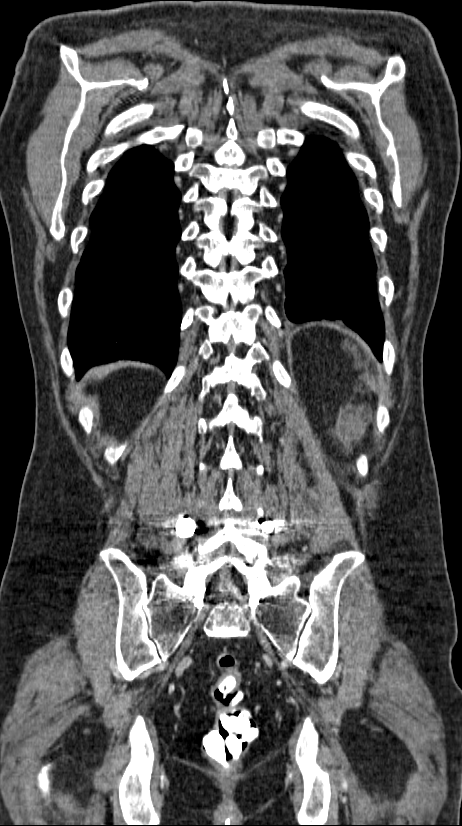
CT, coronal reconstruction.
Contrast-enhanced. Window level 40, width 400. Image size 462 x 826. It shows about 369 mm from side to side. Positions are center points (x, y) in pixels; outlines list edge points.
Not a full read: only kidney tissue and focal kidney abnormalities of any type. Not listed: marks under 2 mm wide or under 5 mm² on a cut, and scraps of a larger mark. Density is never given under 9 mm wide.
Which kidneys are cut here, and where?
No right kidney on this image. No left kidney tissue is outlined on this cut, only the focal lesion.
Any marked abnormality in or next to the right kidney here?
No.
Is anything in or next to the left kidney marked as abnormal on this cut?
Yes. 35 mm focal lesion of the left kidney, at center (355, 425). Focal lesion of the left kidney, 11 mm, at center (369, 378).